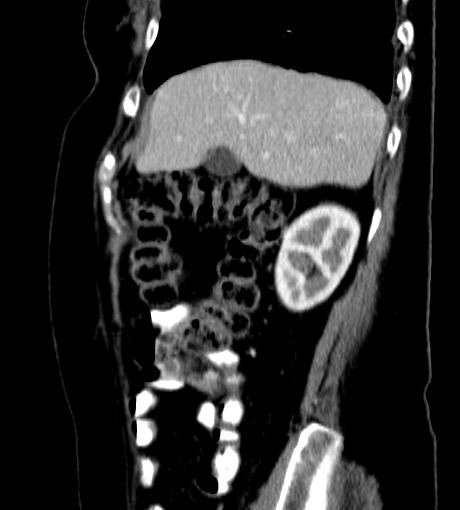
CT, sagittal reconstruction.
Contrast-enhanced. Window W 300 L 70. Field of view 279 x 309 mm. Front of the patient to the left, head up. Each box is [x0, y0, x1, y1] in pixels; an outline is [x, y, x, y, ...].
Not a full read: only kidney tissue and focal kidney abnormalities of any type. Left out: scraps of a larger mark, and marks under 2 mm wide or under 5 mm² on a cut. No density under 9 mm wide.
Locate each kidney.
Right kidney tissue: outline [327, 206, 341, 207, 352, 215, 352, 217, 357, 222, 359, 228, 358, 241, 354, 250, 354, 254, 345, 272, 339, 280, 335, 289, 328, 297, 312, 307, 309, 307, 305, 310, 295, 311, 283, 304, 282, 298, 278, 290, 278, 281, 276, 275, 277, 261, 283, 245, 285, 234, 287, 229, 299, 220, 304, 214, 316, 208].
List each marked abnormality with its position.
No focal lesion is recorded in the right kidney on this cut.